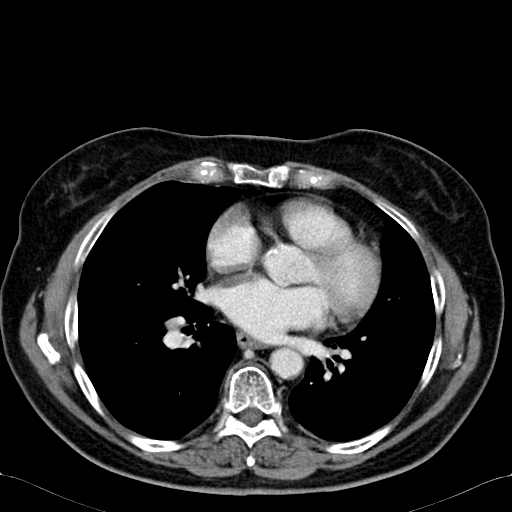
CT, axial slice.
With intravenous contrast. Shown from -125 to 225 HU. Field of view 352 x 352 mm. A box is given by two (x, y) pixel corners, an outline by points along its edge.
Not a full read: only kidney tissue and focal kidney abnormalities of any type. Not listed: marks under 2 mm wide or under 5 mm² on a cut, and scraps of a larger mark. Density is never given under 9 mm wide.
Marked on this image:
The slice lies above the level of the kidney, by about 12 cm; no kidney tissue is cut.